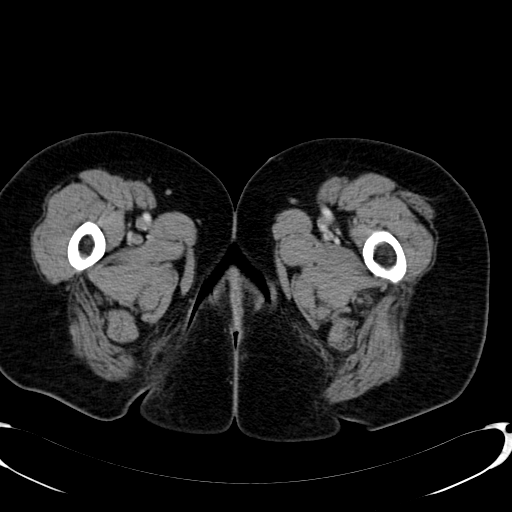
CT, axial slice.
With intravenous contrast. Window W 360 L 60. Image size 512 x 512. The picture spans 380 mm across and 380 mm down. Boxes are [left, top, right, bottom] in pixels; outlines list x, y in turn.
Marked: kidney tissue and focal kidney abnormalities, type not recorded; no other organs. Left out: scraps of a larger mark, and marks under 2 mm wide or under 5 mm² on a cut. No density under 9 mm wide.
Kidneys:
The slice lies below the level of the kidneys, by about 24 cm; no kidney tissue is cut.